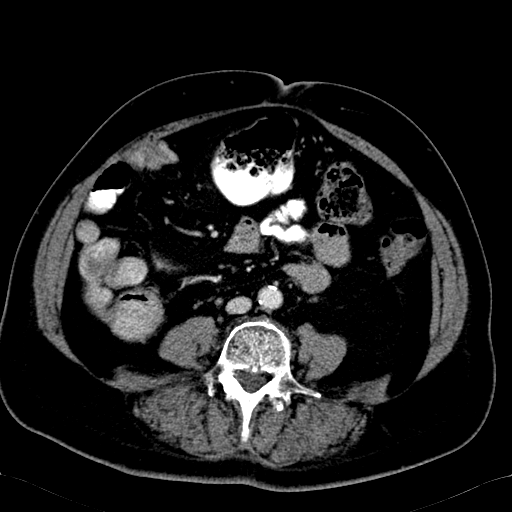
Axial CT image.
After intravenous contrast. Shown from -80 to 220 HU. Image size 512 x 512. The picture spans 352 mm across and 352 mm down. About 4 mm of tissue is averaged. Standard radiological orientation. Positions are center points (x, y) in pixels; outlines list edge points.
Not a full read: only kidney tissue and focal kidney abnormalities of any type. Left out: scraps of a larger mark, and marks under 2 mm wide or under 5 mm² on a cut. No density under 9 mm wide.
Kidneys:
No kidney is on this slice, which lies less than 3 cm below the level of the kidney.